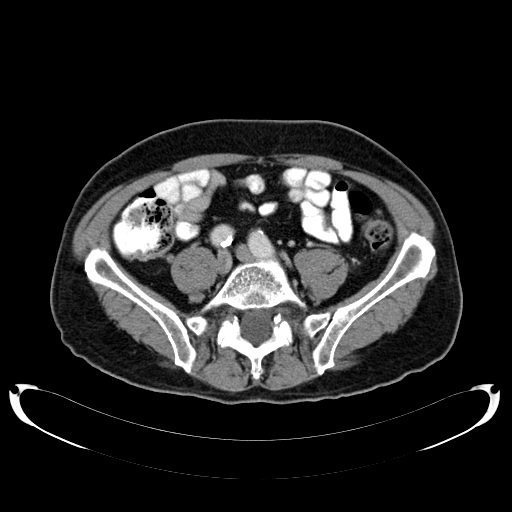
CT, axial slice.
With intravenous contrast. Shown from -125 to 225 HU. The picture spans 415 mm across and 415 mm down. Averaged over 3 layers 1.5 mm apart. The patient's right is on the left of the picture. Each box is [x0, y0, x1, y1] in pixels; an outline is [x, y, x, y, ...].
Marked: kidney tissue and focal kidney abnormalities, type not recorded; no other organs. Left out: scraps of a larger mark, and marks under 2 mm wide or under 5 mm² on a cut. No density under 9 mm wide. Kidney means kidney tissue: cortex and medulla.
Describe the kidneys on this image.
This slice is roughly 6 cm below the level of the kidneys and shows no kidney.